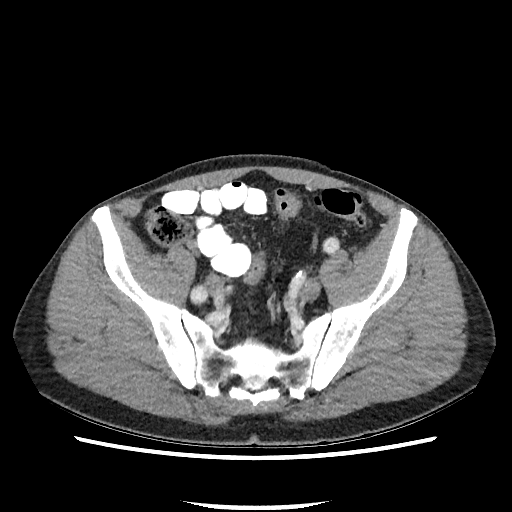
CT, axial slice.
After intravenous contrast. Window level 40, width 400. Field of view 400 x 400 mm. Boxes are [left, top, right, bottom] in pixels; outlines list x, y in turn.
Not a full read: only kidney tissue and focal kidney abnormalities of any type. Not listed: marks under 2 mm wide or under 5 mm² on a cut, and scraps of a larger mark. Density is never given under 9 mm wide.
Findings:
This slice is roughly 12 cm below the level of the kidneys and shows no kidney.